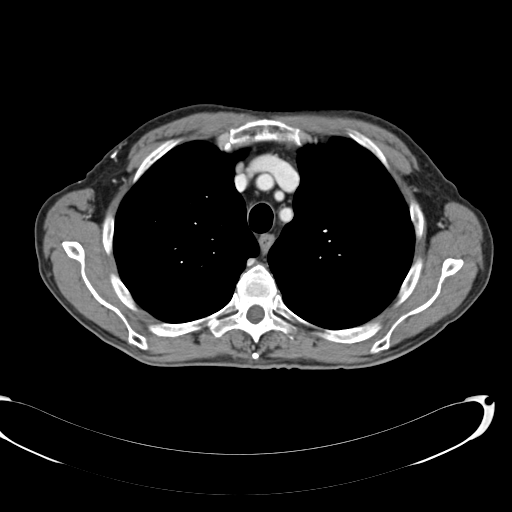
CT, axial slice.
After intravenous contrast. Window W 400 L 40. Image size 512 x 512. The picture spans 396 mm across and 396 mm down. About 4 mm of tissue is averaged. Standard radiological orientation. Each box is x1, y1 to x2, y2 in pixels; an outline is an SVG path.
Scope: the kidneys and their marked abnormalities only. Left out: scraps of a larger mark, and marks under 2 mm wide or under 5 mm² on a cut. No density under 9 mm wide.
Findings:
No kidney is on this slice, which lies about 20 cm above the level of the kidney.